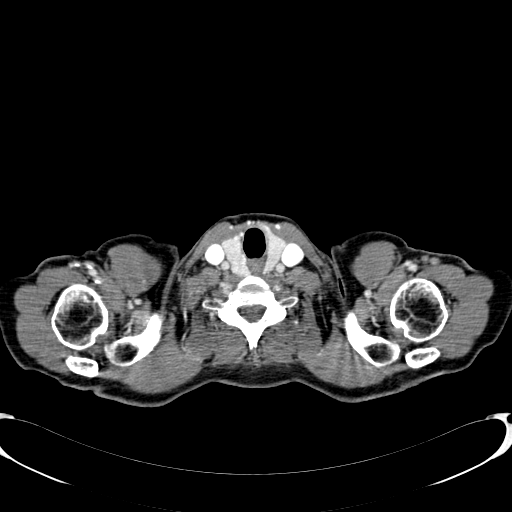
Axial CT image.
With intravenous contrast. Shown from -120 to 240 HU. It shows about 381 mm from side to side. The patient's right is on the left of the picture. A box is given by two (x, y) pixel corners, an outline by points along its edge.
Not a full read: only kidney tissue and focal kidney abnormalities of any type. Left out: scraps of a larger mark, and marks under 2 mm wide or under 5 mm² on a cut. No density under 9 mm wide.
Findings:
The slice lies above the level of the kidneys, by roughly 29 cm; no kidney tissue is cut.